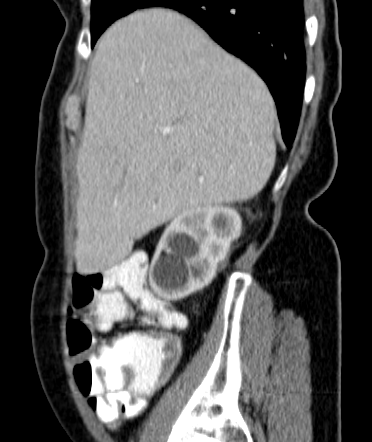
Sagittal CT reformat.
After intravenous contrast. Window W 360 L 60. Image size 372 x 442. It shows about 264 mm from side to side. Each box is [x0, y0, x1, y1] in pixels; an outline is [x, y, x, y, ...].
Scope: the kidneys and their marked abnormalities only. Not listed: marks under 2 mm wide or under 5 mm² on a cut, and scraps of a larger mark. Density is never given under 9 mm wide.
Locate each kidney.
Right kidney tissue: outline [204, 207, 234, 208, 240, 216, 241, 220, 240, 237, 234, 242, 225, 258, 218, 263, 218, 271, 209, 285, 204, 286, 200, 290, 179, 300, 167, 300, 161, 298, 156, 294, 149, 283, 149, 267, 151, 264, 151, 259, 156, 251, 160, 239, 174, 218, 183, 213].
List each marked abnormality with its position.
The right kidney has a focal abnormality of 12 x 6 mm, posterior part, at [216, 257, 230, 274].